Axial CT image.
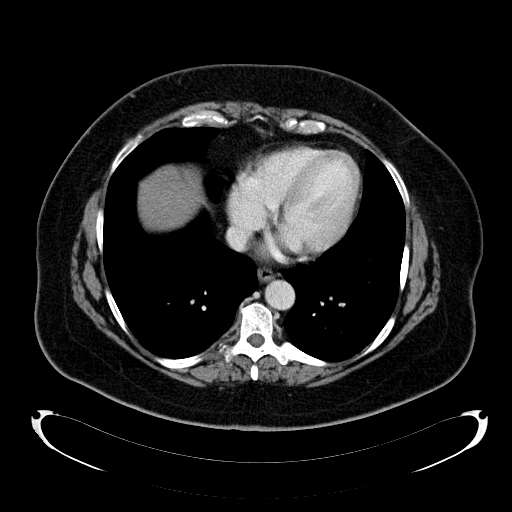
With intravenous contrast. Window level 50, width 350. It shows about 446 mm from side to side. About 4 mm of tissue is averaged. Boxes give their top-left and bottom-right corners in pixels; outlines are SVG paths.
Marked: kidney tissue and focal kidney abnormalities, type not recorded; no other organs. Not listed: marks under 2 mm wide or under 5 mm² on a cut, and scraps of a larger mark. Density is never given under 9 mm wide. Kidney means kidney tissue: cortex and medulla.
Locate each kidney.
The slice lies above the level of the kidneys, by about 9 cm; no kidney tissue is cut.
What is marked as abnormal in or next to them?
None.